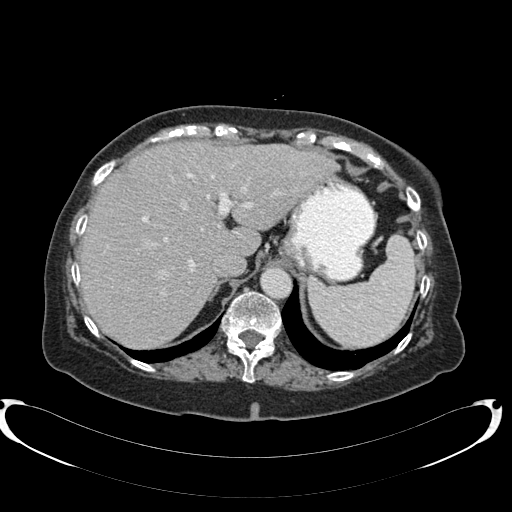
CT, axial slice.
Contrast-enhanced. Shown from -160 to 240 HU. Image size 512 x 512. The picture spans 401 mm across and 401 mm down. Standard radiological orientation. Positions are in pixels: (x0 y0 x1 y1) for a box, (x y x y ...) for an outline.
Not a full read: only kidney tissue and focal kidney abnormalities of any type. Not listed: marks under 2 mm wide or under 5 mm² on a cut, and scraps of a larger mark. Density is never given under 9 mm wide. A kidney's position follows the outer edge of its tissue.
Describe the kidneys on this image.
This slice is less than 3 cm above the level of the kidneys and shows no kidney.